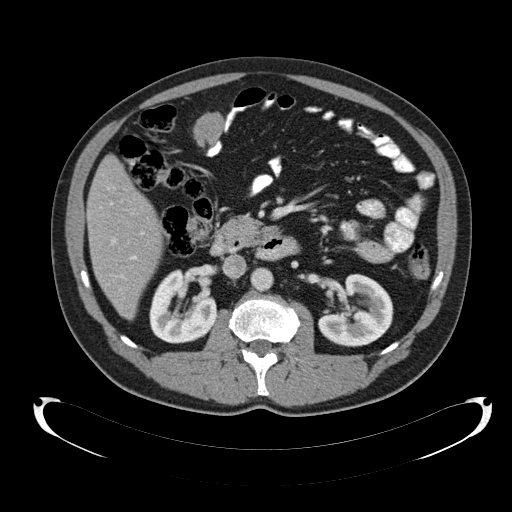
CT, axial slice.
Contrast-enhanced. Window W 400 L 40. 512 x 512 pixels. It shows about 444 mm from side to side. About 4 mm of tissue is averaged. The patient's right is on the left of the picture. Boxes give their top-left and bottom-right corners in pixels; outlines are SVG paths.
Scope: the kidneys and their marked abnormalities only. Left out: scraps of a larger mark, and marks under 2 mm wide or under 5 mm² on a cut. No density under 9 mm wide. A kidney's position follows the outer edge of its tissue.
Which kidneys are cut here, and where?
Right kidney x1=148 y1=268 x2=219 y2=345; the slice crosses its mid portion. The left renal parenchyma is at x1=317 y1=272 x2=395 y2=349, at the level of its mid portion.
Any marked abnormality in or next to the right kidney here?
No. No focal abnormality is marked in the right kidney on this image.
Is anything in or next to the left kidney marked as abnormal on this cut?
No. No lesion is recorded in the left kidney on this cut.